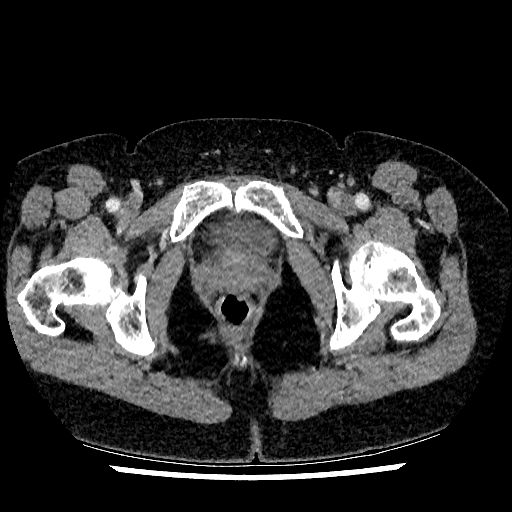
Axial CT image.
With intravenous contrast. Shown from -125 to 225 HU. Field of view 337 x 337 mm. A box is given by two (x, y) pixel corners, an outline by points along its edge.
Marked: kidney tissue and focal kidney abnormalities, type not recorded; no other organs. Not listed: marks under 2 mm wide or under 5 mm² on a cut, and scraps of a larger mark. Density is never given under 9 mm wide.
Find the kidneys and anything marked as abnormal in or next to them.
The slice lies below the level of the kidneys, by roughly 19 cm; no kidney tissue is cut.